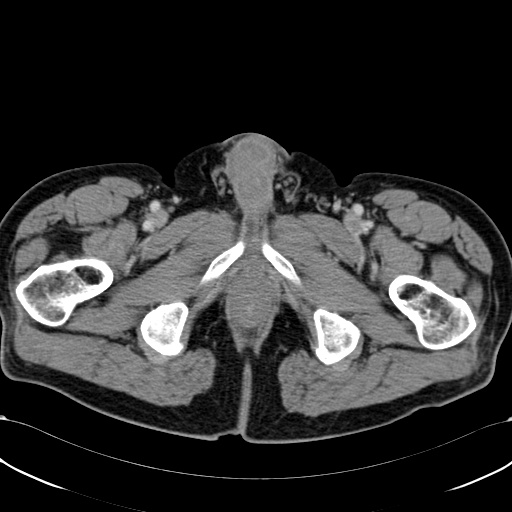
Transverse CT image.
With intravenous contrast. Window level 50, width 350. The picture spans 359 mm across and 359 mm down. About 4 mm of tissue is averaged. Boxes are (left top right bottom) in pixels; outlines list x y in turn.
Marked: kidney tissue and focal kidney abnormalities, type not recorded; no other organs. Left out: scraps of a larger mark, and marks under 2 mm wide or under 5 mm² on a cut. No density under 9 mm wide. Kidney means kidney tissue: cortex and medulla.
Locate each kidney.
The slice lies below the level of the kidneys, by about 20 cm; no kidney tissue is cut.
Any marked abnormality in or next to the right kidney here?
No.
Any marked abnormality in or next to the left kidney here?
No.